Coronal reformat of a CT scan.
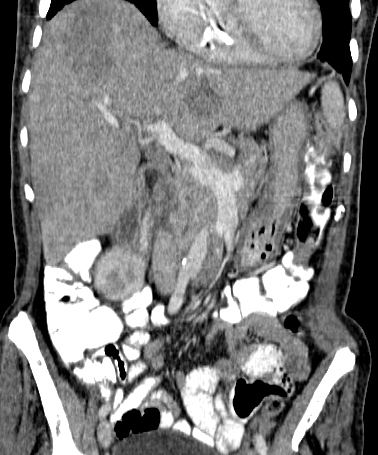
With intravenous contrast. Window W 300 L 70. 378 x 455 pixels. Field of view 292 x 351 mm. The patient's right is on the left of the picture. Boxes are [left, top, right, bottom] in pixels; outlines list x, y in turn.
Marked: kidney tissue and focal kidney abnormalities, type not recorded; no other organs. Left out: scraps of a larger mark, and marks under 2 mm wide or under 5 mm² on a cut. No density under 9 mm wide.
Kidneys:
Right kidney tissue: outline [106, 251, 137, 251, 143, 255, 142, 261, 144, 263, 144, 278, 143, 285, 139, 289, 139, 292, 136, 292, 133, 295, 126, 297, 109, 297, 96, 285, 95, 274, 97, 266, 100, 261, 100, 257]. No left kidney on this image.
The right kidney shows no marked abnormality here.